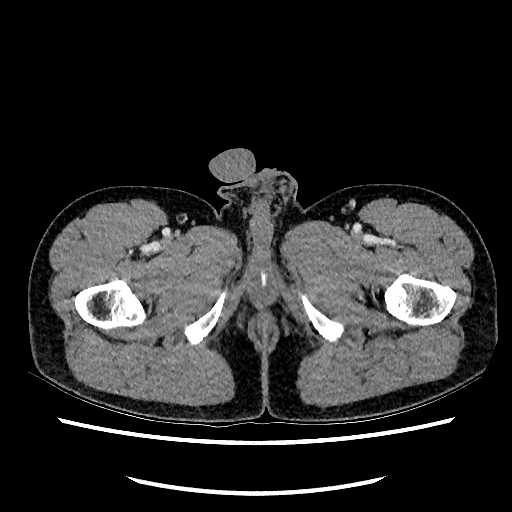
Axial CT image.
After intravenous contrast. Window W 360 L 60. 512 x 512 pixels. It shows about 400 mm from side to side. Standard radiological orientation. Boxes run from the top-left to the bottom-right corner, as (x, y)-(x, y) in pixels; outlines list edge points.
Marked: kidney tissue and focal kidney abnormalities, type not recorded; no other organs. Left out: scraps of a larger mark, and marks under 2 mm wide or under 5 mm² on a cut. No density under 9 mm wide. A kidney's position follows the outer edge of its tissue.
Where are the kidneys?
This slice is about 24 cm below the level of the kidneys and shows no kidney.
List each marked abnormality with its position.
None.